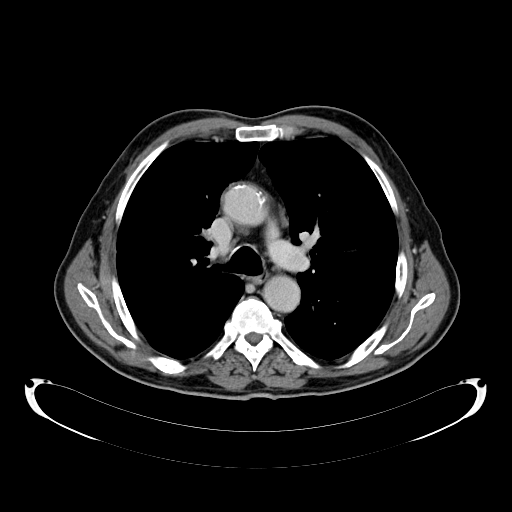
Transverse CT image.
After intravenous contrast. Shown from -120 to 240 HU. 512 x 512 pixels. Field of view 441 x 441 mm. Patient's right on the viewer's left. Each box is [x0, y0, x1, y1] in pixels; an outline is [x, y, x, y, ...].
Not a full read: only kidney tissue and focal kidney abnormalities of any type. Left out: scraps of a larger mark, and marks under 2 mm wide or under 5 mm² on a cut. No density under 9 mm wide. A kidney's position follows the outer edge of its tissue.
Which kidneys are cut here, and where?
This slice is about 16 cm above the level of the kidneys and shows no kidney.
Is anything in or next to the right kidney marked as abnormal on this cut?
No.
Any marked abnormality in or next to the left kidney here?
No.